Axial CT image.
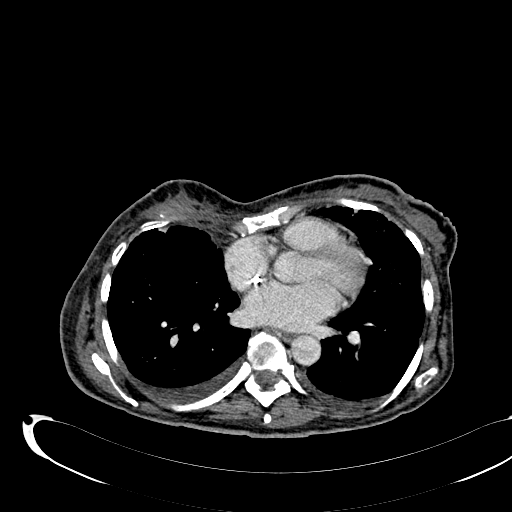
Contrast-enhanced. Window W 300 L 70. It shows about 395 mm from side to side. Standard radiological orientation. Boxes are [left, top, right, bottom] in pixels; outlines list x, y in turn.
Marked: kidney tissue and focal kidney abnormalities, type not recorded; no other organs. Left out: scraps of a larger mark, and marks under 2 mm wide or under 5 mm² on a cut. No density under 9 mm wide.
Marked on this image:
The slice lies above the level of the kidneys, by about 9 cm; no kidney tissue is cut.